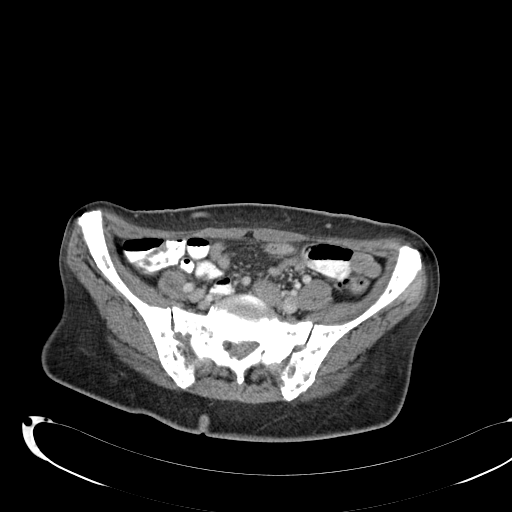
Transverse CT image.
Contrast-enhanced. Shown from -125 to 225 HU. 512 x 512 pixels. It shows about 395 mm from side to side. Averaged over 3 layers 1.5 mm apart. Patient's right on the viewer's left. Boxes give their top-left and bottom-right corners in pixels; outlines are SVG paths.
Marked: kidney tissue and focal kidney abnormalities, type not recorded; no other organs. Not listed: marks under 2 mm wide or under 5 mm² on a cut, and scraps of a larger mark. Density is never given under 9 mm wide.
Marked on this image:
This slice is roughly 4 cm below the level of the kidneys and shows no kidney.